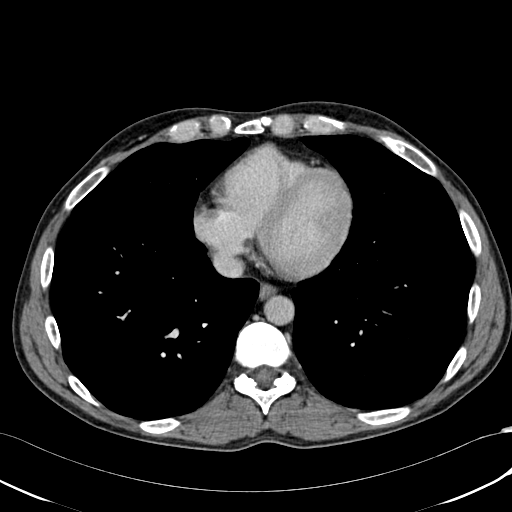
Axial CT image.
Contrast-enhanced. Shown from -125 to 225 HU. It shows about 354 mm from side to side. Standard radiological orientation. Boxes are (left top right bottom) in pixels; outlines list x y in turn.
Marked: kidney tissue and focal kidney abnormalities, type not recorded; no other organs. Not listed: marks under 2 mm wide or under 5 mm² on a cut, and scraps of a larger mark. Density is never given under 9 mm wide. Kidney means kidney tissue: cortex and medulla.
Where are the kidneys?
The slice lies above the level of the kidneys, by roughly 9 cm; no kidney tissue is cut.
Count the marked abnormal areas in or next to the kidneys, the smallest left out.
None.